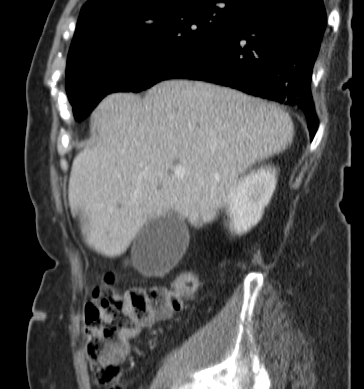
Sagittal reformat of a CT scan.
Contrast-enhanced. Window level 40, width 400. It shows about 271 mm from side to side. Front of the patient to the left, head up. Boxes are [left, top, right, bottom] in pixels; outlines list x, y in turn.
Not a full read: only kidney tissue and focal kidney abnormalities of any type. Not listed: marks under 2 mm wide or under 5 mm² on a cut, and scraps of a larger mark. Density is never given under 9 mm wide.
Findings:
Right kidney tissue: outline [267, 166, 272, 169, 278, 170, 278, 174, 274, 192, 263, 211, 261, 220, 246, 233, 239, 234, 233, 232, 228, 227, 228, 216, 225, 213, 225, 204, 228, 195, 237, 182, 256, 169].